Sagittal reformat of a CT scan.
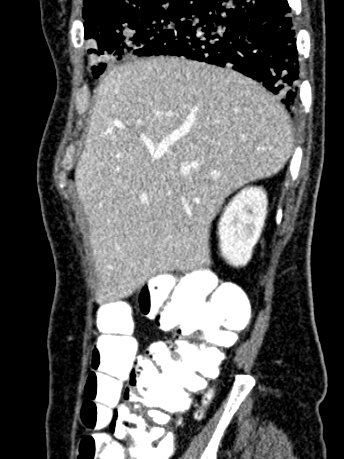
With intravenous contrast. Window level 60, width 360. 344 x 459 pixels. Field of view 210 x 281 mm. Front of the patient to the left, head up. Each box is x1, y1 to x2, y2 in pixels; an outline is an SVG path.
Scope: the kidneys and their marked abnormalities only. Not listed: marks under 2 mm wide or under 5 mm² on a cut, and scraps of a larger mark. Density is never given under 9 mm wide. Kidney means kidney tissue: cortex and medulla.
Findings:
The right renal parenchyma is at x1=217 y1=187 x2=270 y2=268.
The right kidney shows no marked abnormality here.